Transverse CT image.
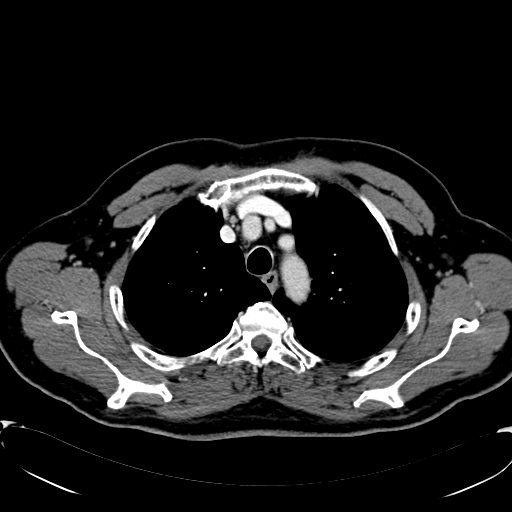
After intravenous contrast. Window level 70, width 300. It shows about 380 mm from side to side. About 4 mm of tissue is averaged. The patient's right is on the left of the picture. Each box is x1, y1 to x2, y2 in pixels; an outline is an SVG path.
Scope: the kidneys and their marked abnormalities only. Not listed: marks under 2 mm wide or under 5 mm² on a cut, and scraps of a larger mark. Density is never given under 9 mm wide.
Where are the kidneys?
This slice is about 21 cm above the level of the kidney and shows no kidney.
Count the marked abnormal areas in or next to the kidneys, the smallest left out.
None.